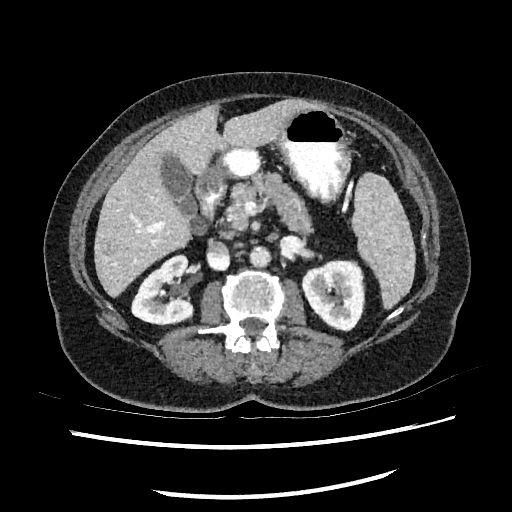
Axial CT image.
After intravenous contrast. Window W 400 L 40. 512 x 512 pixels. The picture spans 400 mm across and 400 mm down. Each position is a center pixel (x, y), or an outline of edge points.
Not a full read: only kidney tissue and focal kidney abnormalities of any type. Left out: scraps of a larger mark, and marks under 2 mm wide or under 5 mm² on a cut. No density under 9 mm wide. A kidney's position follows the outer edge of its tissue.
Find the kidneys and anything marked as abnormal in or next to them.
Right kidney tissue: outline (178, 255) (183, 255) (187, 258) (188, 264) (186, 269) (179, 277) (175, 278) (170, 284) (165, 284) (157, 294) (157, 298) (153, 298) (157, 299) (161, 303) (166, 303) (174, 299) (186, 300) (192, 305) (192, 315) (183, 321) (172, 324) (155, 324) (146, 322) (137, 315) (135, 318) (135, 315) (133, 315) (131, 307) (133, 300) (143, 282) (152, 272) (159, 269) (166, 262), at the level of its middle third. Left kidney tissue: outline (336, 261) (351, 261) (362, 270) (363, 310) (357, 320) (359, 321) (355, 325) (356, 326) (353, 329) (349, 331) (338, 329) (328, 323) (317, 312) (314, 311) (309, 304) (303, 289) (303, 280) (308, 271) (323, 267) (331, 262); the slice crosses its upper third.
No focal abnormality is marked in either kidney on this image.